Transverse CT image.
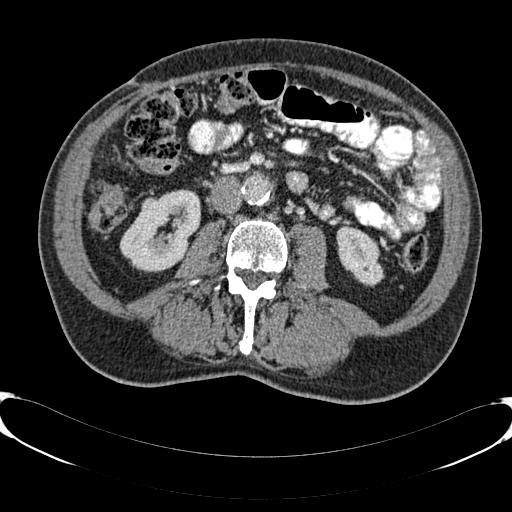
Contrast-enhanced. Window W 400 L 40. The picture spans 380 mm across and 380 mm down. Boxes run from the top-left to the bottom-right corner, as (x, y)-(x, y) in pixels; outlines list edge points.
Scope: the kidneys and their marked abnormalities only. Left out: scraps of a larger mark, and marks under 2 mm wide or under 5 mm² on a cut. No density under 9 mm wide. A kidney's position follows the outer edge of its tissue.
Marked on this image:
The right renal parenchyma is at (118, 188)-(203, 274). The left renal parenchyma is at (335, 225)-(385, 286), cut through its lower pole.
No lesion is recorded in the left kidney on this cut.